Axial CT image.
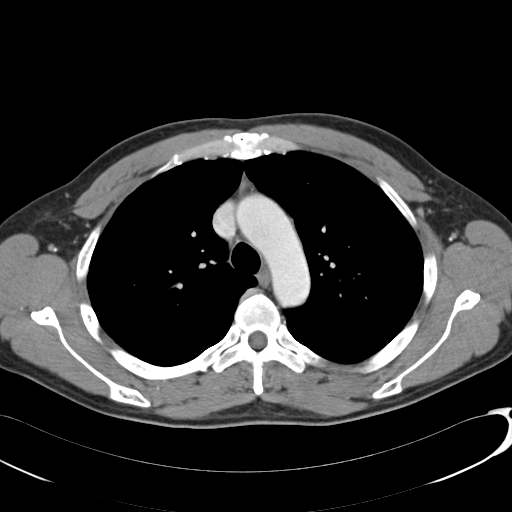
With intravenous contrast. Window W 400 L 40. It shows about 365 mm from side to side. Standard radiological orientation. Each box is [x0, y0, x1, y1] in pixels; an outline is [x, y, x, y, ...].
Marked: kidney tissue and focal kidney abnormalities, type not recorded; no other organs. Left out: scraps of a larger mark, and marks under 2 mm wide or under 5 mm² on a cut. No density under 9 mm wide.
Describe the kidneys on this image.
The slice lies above the level of the kidneys, by roughly 20 cm; no kidney tissue is cut.